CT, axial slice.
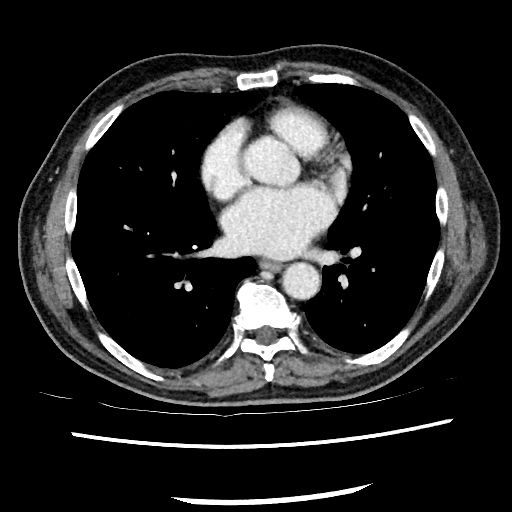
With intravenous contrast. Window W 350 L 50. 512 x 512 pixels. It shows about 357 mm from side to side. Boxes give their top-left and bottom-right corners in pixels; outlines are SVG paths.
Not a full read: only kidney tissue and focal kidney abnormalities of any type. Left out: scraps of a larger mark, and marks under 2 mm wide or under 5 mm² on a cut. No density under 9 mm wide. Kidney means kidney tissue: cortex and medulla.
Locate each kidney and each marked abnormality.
The slice lies above the level of the kidneys, by roughly 10 cm; no kidney tissue is cut.